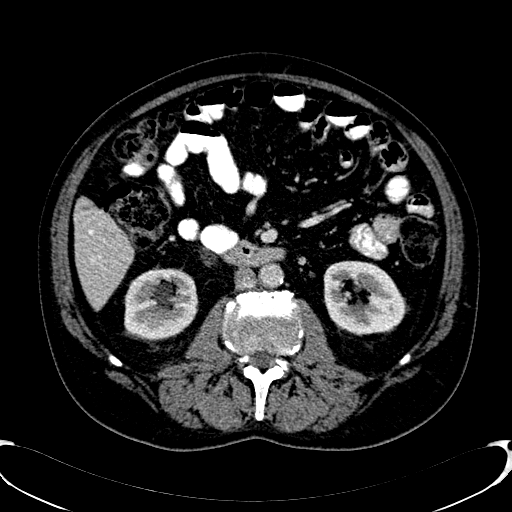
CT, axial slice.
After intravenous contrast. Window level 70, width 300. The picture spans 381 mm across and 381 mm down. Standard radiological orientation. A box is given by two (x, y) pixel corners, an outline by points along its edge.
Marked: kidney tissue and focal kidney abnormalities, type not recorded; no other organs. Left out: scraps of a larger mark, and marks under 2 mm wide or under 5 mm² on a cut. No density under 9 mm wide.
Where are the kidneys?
The right renal parenchyma is at (123, 267)-(198, 342). The left renal parenchyma is at (322, 259)-(408, 337).
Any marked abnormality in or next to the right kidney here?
No. No focal abnormality is recorded in the right kidney on this cut.
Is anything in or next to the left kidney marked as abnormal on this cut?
No. No focal abnormality is recorded in the left kidney on this cut.